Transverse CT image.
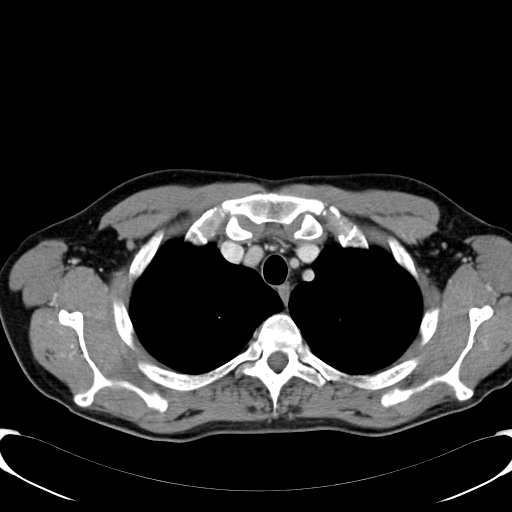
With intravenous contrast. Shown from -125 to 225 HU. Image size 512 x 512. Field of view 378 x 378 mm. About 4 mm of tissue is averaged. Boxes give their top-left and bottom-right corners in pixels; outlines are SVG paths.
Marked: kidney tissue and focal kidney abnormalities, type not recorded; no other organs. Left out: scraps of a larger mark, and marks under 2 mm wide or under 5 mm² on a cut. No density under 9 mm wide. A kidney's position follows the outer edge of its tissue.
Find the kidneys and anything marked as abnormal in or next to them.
The slice lies above the level of the kidney, by roughly 25 cm; no kidney tissue is cut.